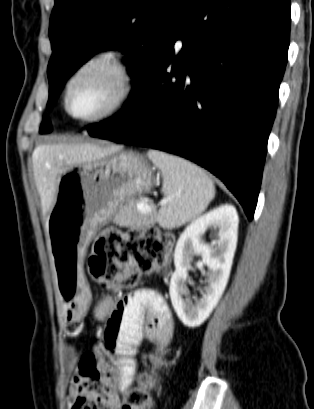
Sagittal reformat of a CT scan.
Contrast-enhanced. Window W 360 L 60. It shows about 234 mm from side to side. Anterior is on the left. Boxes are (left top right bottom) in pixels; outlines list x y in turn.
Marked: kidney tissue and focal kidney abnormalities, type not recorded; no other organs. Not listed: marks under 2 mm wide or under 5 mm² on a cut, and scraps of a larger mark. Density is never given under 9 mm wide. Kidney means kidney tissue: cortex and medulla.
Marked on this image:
Left kidney tissue: outline (224 204 233 205 237 210 239 216 237 245 235 247 230 276 221 298 205 322 194 328 186 327 179 319 172 306 169 291 170 279 175 269 175 246 183 231 191 222 193 222 208 211).
No focal abnormality is marked in the left kidney on this image.